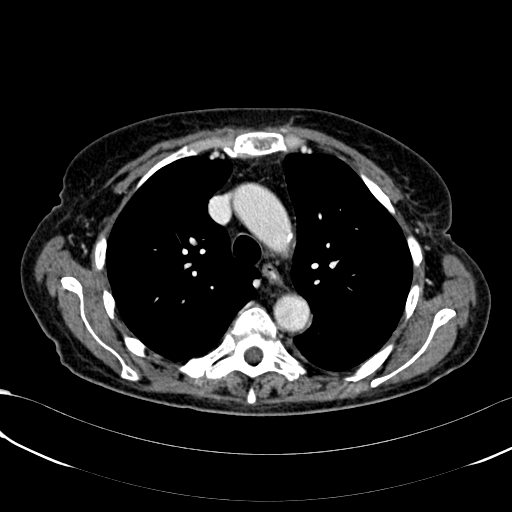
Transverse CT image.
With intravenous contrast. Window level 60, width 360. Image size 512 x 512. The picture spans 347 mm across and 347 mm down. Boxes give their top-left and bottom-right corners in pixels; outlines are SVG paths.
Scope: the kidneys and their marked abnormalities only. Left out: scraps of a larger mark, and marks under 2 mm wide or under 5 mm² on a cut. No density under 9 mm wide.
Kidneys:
No kidney is on this slice, which lies roughly 15 cm above the level of the kidneys.